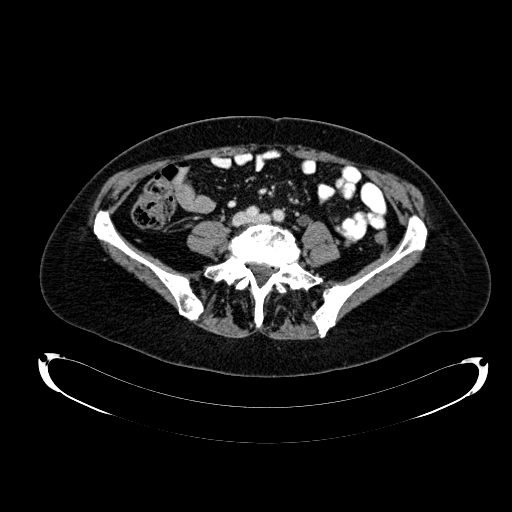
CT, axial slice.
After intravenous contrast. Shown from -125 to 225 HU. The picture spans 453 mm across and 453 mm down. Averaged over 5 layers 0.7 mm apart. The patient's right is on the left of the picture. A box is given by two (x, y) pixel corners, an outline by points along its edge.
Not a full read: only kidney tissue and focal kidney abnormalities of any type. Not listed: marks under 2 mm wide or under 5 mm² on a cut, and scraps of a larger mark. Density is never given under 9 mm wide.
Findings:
This slice is roughly 3 cm below the level of the kidneys and shows no kidney.